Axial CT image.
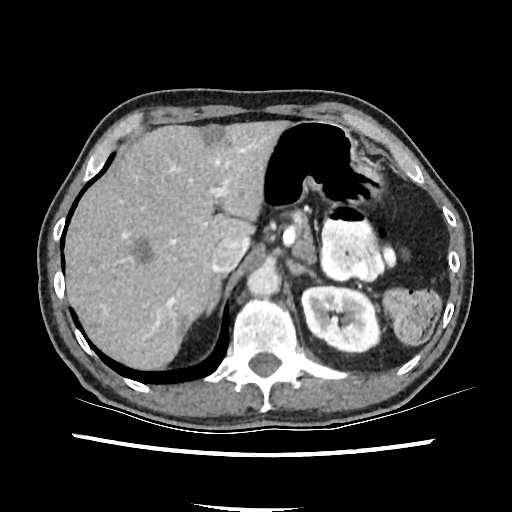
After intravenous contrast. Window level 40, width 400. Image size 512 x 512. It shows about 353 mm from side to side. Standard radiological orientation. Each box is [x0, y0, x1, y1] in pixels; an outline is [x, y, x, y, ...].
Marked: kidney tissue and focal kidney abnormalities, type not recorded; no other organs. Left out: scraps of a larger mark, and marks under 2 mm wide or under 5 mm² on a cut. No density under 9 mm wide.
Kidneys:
No right kidney on this image. Left kidney tissue: outline [316, 286, 344, 287, 345, 289, 351, 289, 355, 290, 356, 292, 363, 293, 370, 300, 371, 304, 374, 307, 374, 314, 376, 315, 377, 322, 379, 323, 379, 341, 373, 347, 369, 348, 364, 352, 351, 353, 338, 350, 337, 348, 329, 345, 324, 339, 319, 338, 318, 336, 313, 334, 310, 331, 309, 327, 307, 326, 305, 308, 302, 304, 302, 294, 306, 289].
No focal abnormality is marked in the left kidney on this image.